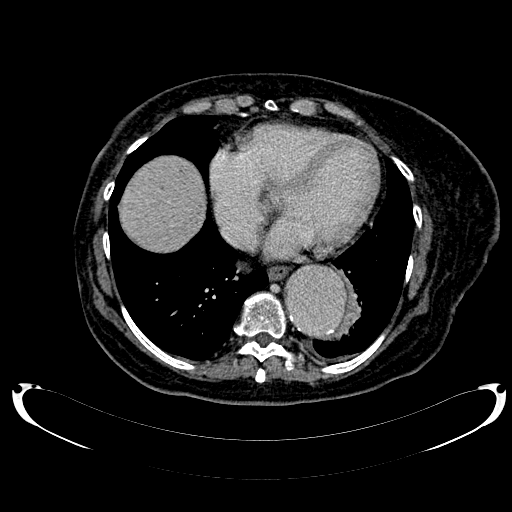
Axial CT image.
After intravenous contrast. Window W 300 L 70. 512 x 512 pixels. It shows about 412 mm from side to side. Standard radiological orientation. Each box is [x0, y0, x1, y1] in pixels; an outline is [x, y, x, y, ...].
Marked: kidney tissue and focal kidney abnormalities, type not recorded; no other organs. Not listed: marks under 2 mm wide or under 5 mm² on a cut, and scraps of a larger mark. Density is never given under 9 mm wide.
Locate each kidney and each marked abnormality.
No kidney is on this slice, which lies about 8 cm above the level of the kidneys.